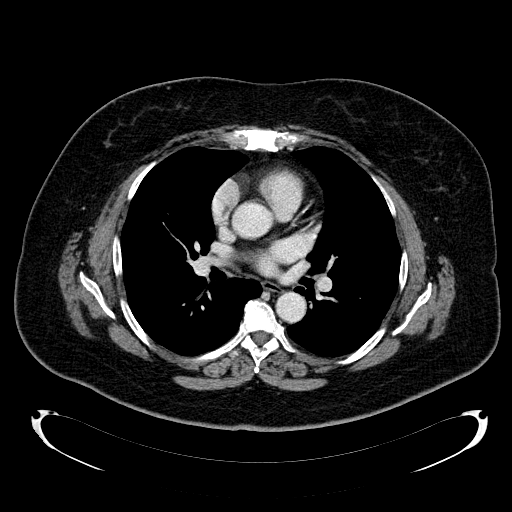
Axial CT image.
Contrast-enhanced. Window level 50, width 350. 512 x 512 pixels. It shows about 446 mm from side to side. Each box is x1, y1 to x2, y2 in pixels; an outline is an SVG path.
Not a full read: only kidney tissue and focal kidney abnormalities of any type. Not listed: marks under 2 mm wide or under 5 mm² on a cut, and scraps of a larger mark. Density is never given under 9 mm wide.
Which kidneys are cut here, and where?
The slice lies above the level of the kidneys, by roughly 15 cm; no kidney tissue is cut.
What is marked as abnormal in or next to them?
None.